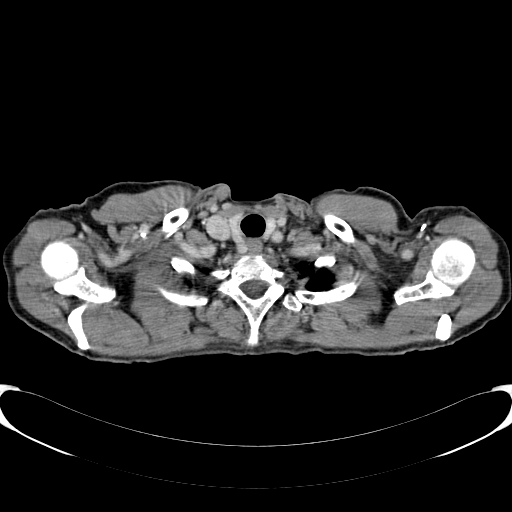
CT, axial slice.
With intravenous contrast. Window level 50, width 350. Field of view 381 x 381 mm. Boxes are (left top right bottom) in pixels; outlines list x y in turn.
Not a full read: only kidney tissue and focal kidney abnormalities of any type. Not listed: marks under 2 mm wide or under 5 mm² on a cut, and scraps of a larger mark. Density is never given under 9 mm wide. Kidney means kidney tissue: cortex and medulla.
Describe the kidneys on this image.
No kidney is on this slice, which lies about 24 cm above the level of the kidneys.